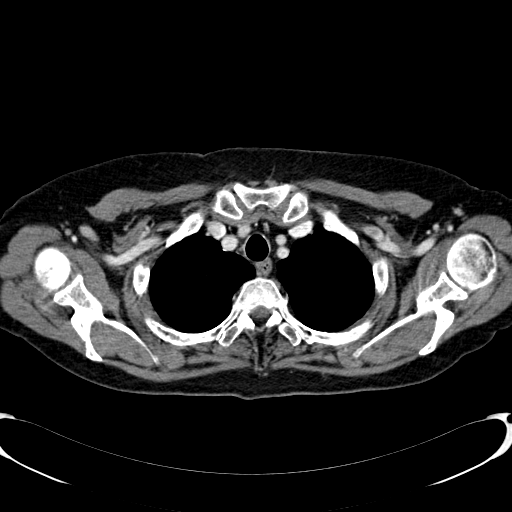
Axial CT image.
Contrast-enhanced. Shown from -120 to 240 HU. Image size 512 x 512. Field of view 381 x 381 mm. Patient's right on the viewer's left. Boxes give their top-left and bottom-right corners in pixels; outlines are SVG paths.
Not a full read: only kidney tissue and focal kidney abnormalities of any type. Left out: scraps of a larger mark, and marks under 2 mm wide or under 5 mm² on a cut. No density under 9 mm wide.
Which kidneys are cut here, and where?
This slice is about 24 cm above the level of the kidney and shows no kidney.
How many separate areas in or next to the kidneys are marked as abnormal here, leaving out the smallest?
None.